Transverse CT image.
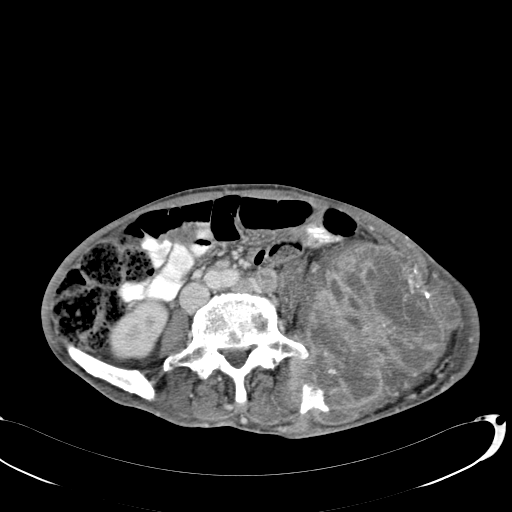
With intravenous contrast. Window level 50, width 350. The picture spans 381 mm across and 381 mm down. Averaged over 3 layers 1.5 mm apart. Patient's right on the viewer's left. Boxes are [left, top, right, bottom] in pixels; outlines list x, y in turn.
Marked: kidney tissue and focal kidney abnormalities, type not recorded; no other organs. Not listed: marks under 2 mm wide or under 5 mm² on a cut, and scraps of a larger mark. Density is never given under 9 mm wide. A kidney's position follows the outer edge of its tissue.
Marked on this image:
The right renal parenchyma is at [109, 301, 170, 359]; the slice crosses its lower pole. No left kidney on this image.
No focal abnormality is marked in the right kidney on this image.